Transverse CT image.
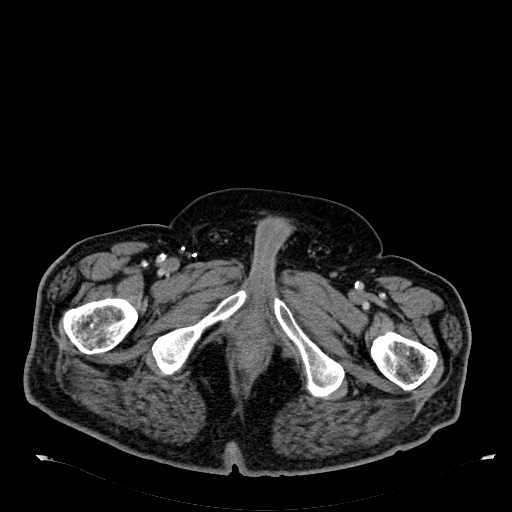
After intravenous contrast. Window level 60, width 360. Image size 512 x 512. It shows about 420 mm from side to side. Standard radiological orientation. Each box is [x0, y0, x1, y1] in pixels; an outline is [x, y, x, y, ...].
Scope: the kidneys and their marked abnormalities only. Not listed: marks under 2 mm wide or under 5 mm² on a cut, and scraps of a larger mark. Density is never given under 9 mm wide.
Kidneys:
The slice lies below the level of the kidneys, by about 24 cm; no kidney tissue is cut.